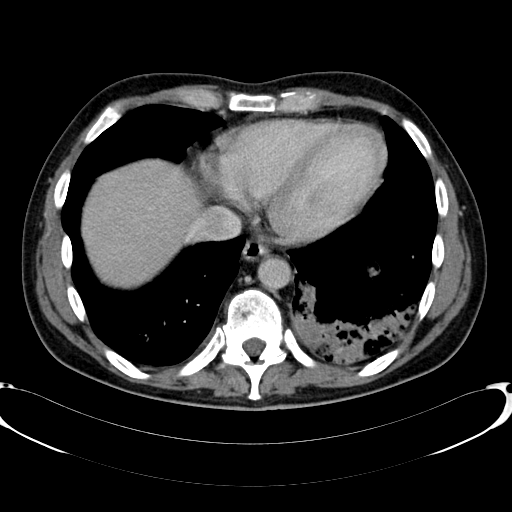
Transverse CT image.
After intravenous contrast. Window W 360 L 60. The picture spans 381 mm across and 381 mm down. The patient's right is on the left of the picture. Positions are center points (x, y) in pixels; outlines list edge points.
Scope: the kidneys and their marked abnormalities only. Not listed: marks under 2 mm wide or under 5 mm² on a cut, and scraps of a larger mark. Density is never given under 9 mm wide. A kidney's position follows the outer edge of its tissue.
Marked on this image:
This slice is roughly 5 cm above the level of the kidneys and shows no kidney.